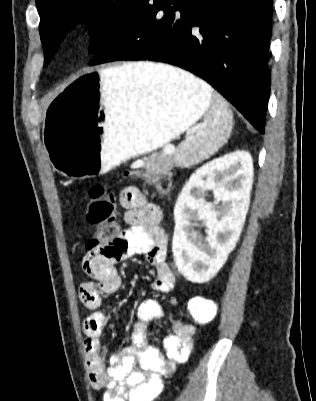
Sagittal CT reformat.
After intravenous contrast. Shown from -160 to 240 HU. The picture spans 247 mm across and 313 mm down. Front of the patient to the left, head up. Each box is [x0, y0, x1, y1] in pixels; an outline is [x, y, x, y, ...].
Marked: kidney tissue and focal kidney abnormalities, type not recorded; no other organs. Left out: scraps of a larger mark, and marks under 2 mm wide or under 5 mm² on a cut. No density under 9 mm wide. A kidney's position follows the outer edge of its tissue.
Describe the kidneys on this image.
The left renal parenchyma is at [170, 148, 256, 285].
The left kidney shows no marked focal lesion here.